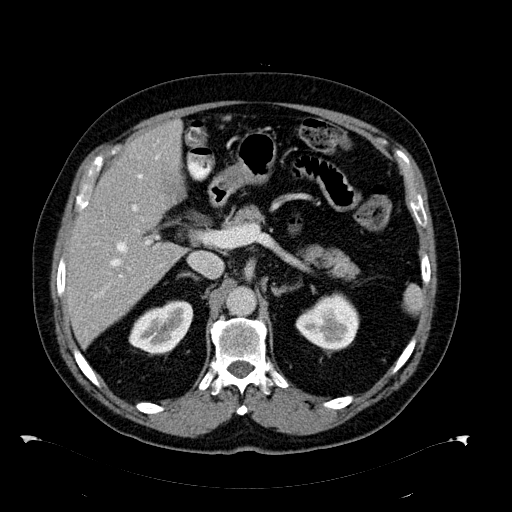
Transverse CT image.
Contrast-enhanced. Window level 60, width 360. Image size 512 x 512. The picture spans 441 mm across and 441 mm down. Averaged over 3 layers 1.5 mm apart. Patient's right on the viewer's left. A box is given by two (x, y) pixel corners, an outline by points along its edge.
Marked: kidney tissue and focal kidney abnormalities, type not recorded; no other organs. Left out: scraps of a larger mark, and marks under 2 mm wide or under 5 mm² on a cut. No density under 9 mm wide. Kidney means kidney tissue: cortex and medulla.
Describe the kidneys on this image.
The right renal parenchyma is at (128, 299)-(195, 356), cut through its upper pole. Left kidney tissue: (294, 292)-(361, 351), at the level of its upper pole.
No abnormality is recorded in either kidney on this cut.